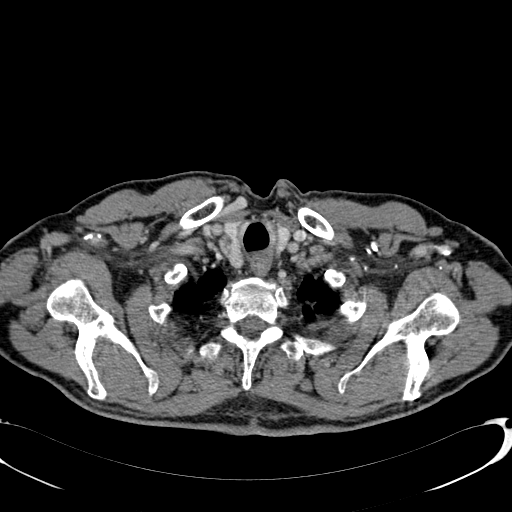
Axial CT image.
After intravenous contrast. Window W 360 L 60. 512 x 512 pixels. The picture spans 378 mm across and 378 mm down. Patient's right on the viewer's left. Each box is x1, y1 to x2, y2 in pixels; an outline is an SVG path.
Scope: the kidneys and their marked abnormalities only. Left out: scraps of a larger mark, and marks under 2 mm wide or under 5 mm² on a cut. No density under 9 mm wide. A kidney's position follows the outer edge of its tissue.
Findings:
The slice lies above the level of the kidneys, by about 30 cm; no kidney tissue is cut.